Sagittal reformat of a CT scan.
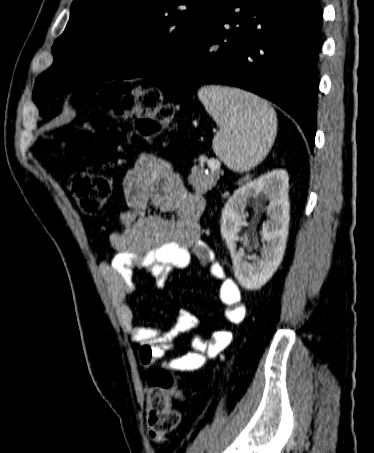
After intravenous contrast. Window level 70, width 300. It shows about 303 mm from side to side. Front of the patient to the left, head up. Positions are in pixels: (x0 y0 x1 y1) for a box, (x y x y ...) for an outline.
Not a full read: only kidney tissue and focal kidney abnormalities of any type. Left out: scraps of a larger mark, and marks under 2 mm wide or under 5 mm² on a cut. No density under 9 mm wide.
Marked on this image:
Left kidney tissue: outline (276 168 282 168 285 170 288 176 289 228 286 248 284 249 283 259 280 266 270 279 270 281 268 281 260 289 247 291 241 288 239 282 234 276 233 261 230 257 228 249 226 248 226 245 220 233 220 219 222 217 223 209 226 202 241 185 248 183 260 176 263 176 267 172 270 172).
Lesion in the left renal pelvis, at (245 242 255 245); seen only at its margin on this cut.